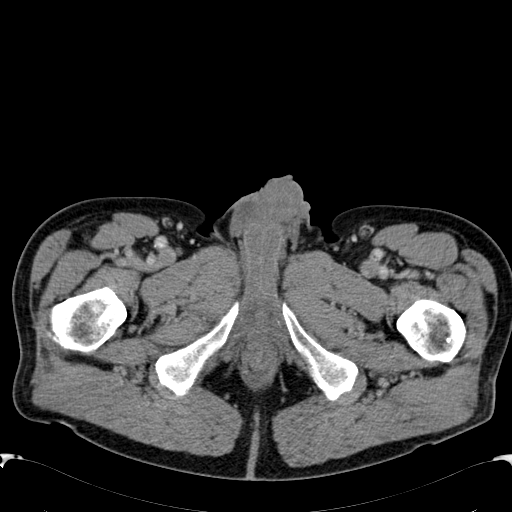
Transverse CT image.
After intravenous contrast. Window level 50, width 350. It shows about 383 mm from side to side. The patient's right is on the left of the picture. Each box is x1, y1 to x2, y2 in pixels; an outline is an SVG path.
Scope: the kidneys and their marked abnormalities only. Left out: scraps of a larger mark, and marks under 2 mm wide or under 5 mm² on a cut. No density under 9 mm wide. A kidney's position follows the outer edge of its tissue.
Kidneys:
The slice lies below the level of the kidneys, by roughly 23 cm; no kidney tissue is cut.